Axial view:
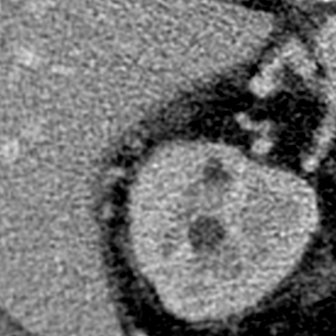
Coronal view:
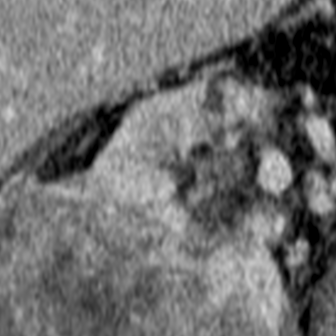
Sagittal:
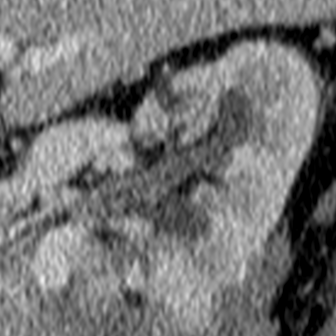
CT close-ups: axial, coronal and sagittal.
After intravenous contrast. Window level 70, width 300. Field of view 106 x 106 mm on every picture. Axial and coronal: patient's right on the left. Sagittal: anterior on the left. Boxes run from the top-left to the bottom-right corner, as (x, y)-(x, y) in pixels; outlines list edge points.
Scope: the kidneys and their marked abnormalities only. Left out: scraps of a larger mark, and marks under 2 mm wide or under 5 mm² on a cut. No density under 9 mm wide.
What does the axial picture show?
Right kidney (126, 136)-(322, 327).
Focal abnormality of the right kidney, anterior part, 10 mm, at (199, 155)-(234, 184).
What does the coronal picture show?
Right kidney tissue: in two parts, outline (205, 76) (208, 79) (206, 97) (202, 107) (208, 113) (221, 113) (224, 111) (227, 99) (222, 85) (226, 80) (238, 80) (249, 82) (253, 85) (261, 85) (274, 92) (274, 102) (270, 107) (242, 121) (235, 127) (228, 128) (223, 132) (212, 133) (184, 158) (176, 172) (176, 207) (154, 208) (148, 204) (128, 204) (118, 199) (102, 198) (103, 187) (97, 178) (98, 169) (93, 164) (120, 126) (127, 112) (157, 90) (169, 89) (187, 81) (198, 80) and outline (205, 232) (237, 233) (258, 241) (274, 257) (282, 272) (284, 285) (291, 302) (279, 312) (262, 313) (251, 307) (243, 297) (221, 292) (224, 284) (222, 280) (217, 279) (205, 266) (192, 264) (192, 260) (202, 253) (196, 248).
- Right renal focal abnormality, outline (91, 167) (99, 168) (97, 177) (102, 182) (102, 196) (104, 198) (120, 199) (126, 203) (150, 204) (156, 208) (189, 209) (191, 220) (198, 224) (202, 232) (202, 241) (196, 248) (203, 254) (189, 262) (195, 265) (206, 266) (218, 279) (224, 281) (222, 289) (224, 293) (243, 296) (253, 307) (261, 312) (277, 312) (286, 304) (300, 304) (294, 311) (300, 320) (298, 335) (0, 335) (0, 190) (15, 189) (20, 185) (54, 184) (64, 176) (80, 175); cut off by the picture's edge.
- 11 mm focal abnormality of the right kidney, at (200, 78)-(229, 115).
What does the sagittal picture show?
Right kidney tissue: outline (258, 37) (274, 38) (301, 54) (318, 82) (322, 93) (322, 109) (313, 145) (308, 150) (304, 163) (289, 192) (289, 197) (284, 207) (282, 224) (274, 231) (270, 240) (271, 245) (263, 250) (262, 255) (253, 266) (234, 279) (227, 281) (215, 280) (209, 277) (216, 268) (214, 266) (206, 266) (197, 270) (190, 270) (183, 275) (170, 277) (160, 272) (152, 263) (163, 253) (162, 252) (127, 250) (119, 247) (91, 246) (87, 244) (87, 234) (89, 232) (98, 232) (105, 236) (142, 236) (153, 231) (197, 232) (204, 228) (209, 214) (218, 205) (221, 190) (235, 153) (249, 139) (250, 135) (252, 111) (234, 96) (223, 100) (219, 105) (218, 112) (196, 123) (190, 124) (183, 132) (166, 133) (161, 137) (132, 136) (128, 144) (120, 150) (105, 151) (89, 156) (73, 176) (67, 189) (49, 191) (37, 195) (28, 204) (24, 213) (14, 224) (19, 227) (46, 227) (47, 232) (38, 237) (22, 237) (0, 245) (0, 181) (11, 176) (24, 162) (32, 144) (41, 132) (62, 119) (86, 119) (94, 117) (97, 119) (113, 120) (118, 124) (131, 124) (134, 120) (138, 105) (147, 93) (153, 95) (157, 100) (158, 106) (164, 112) (180, 113) (188, 107) (182, 102) (185, 97) (173, 92) (172, 85) (176, 71) (184, 70) (197, 61) (215, 61) (236, 44) (247, 42) (partly outside the picture).
Focal abnormality of the right kidney, outline (106, 218) (147, 219) (149, 221) (149, 234) (140, 237) (124, 237) (114, 232) (91, 232) (88, 234) (88, 243) (90, 245) (117, 246) (130, 250) (161, 251) (164, 253) (153, 264) (169, 276) (180, 275) (188, 270) (213, 265) (217, 267) (211, 275) (211, 278) (229, 280) (253, 265) (261, 255) (264, 247) (276, 241) (287, 241) (290, 247) (287, 262) (290, 269) (282, 281) (281, 292) (269, 308) (269, 316) (273, 326) (272, 332) (268, 335) (0, 335) (0, 244) (19, 237) (39, 236) (45, 232) (64, 226) (91, 224); cut off by the picture's edge.
14 mm focal abnormality of the right kidney, at (149, 78)-(191, 116).
The focal abnormality at (199, 155)-(234, 184) (axial), (200, 78)-(229, 115) (coronal) and (149, 78)-(191, 116) (sagittal) is one and the same: right kidney, transverse 10 mm, AP 12 mm, craniocaudal 11 mm.